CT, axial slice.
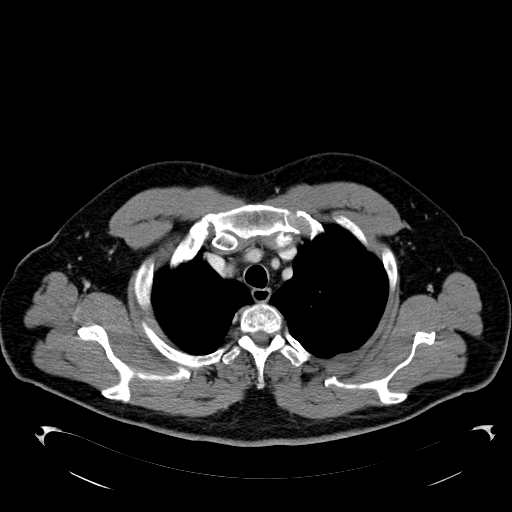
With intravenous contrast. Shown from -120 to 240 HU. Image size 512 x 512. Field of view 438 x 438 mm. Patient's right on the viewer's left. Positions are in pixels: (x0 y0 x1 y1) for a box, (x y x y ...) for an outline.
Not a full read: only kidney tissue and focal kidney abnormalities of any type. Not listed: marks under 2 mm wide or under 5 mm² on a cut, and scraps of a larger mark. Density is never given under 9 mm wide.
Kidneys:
No kidney is on this slice, which lies about 24 cm above the level of the kidneys.